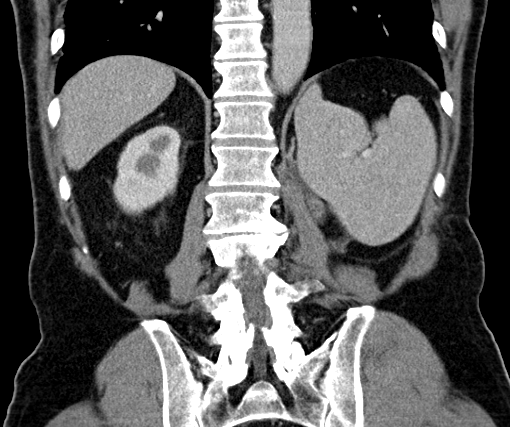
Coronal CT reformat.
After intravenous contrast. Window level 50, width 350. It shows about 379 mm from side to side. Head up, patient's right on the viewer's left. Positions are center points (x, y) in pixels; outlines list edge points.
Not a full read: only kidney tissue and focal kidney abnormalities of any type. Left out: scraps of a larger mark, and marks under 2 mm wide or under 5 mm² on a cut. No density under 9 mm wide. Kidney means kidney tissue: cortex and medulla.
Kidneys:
Right kidney tissue: outline (157, 126) (173, 127) (179, 132) (181, 138) (179, 153) (180, 169) (177, 185) (175, 191) (172, 194) (152, 208) (144, 211) (141, 214) (130, 214) (122, 209) (114, 195) (114, 185) (118, 176) (118, 163) (122, 152) (127, 144) (135, 136) (147, 131) (150, 128). The left kidney is not seen on this cut.
No lesion is recorded in the right kidney on this cut.